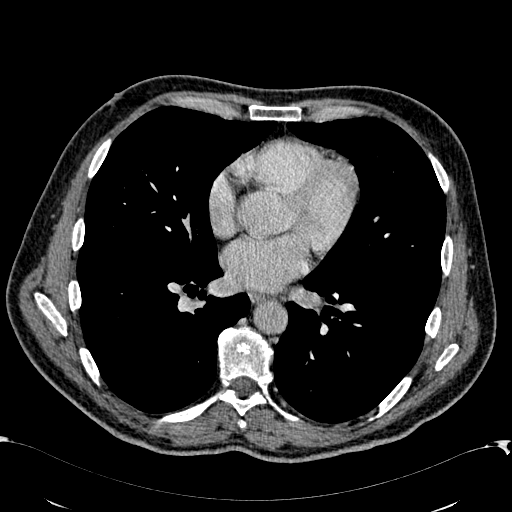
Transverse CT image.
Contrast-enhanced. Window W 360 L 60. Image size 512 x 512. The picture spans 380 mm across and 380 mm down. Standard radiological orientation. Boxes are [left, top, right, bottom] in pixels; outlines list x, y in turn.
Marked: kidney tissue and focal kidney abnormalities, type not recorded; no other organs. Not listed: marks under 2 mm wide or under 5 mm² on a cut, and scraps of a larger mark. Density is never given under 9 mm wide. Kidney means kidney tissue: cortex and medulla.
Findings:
No kidney is on this slice, which lies about 9 cm above the level of the kidneys.